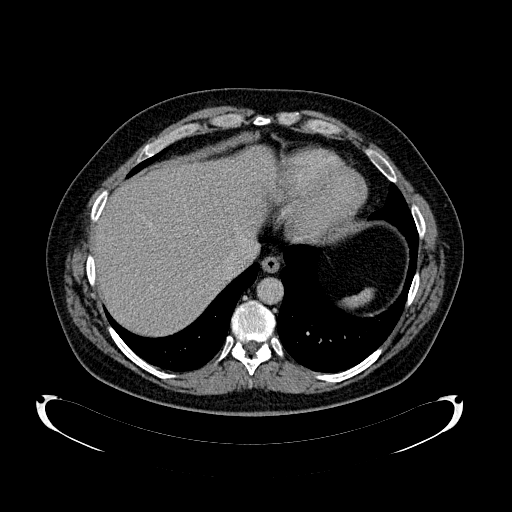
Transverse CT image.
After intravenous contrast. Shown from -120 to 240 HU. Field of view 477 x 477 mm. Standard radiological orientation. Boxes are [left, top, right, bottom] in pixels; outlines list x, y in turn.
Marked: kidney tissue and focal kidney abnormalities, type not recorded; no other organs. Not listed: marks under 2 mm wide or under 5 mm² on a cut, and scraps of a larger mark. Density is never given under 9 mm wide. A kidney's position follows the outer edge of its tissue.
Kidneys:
The slice lies above the level of the kidneys, by roughly 6 cm; no kidney tissue is cut.